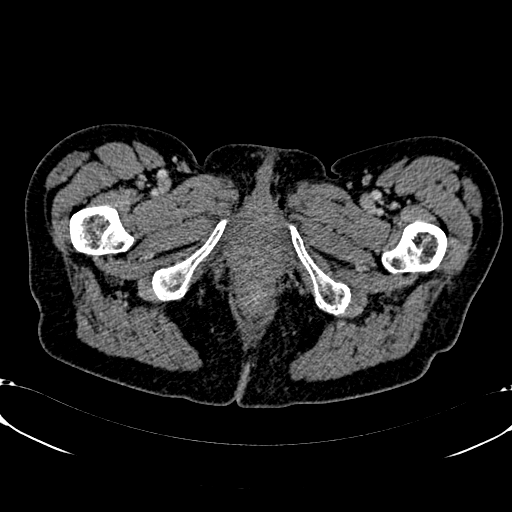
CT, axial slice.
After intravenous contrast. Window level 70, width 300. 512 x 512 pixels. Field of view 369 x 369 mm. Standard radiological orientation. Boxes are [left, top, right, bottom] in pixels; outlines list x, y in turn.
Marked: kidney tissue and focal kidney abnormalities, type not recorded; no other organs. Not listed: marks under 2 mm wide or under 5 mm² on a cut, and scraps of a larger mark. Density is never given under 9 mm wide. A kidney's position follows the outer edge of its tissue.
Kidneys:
No kidney is on this slice, which lies about 21 cm below the level of the kidneys.